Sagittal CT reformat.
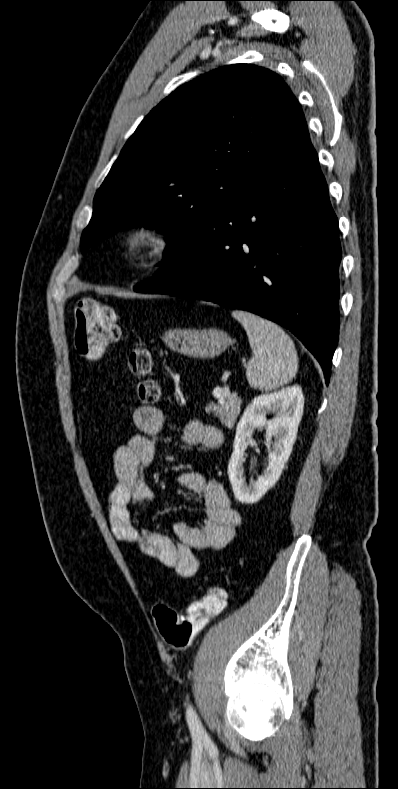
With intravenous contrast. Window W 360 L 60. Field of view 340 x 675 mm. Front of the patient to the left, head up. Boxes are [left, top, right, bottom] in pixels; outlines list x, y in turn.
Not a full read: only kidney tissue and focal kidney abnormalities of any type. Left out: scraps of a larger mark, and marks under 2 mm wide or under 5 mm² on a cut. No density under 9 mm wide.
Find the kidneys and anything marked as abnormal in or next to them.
The left renal parenchyma is at [225, 384, 307, 507].
No focal abnormality is marked in the left kidney on this image.